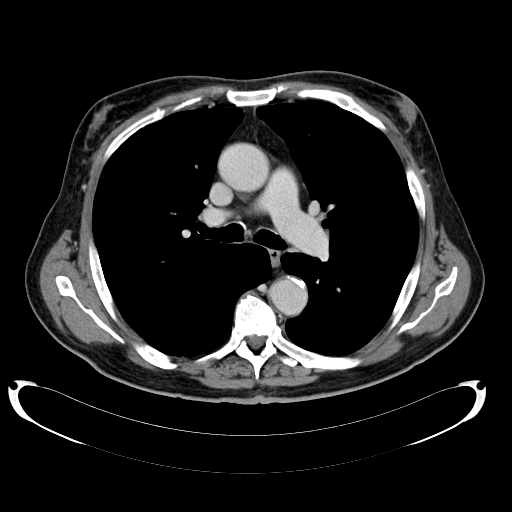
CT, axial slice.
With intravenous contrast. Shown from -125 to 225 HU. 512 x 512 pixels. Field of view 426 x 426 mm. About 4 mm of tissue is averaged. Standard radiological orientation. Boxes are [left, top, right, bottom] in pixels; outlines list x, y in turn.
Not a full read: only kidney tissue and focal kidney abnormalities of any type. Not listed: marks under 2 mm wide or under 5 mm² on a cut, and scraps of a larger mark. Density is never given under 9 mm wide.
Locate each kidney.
The slice lies above the level of the kidneys, by roughly 15 cm; no kidney tissue is cut.
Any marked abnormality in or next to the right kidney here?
No.
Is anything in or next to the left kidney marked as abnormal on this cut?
No.